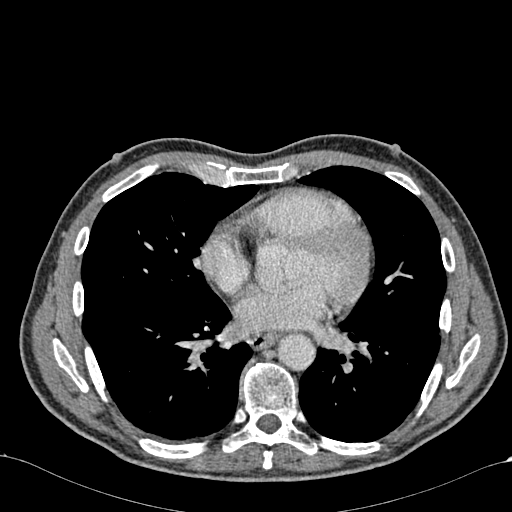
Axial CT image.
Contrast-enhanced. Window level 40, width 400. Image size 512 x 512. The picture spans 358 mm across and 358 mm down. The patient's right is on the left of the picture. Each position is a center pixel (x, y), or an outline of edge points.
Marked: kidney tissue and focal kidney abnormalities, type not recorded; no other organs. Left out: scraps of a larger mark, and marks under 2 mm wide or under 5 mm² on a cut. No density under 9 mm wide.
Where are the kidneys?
This slice is roughly 12 cm above the level of the kidney and shows no kidney.
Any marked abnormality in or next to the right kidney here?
No.
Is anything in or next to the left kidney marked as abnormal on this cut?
No.